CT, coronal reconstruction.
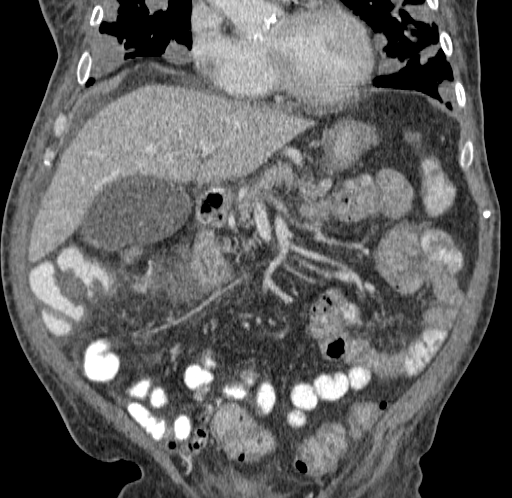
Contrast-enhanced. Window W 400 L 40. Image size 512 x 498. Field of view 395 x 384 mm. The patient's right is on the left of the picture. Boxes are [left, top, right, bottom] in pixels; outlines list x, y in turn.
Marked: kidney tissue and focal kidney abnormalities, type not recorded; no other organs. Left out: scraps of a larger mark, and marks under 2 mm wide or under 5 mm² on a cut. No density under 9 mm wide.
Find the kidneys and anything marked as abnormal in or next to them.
No right kidney tissue is outlined on this cut, only the focal lesion. The left kidney is not seen on this cut.
[{"finding": "focal lesion", "kidney": "right", "size": "17 x 8 mm", "location": "[123, 248, 145, 262]"},
{"finding": "focal lesion", "kidney": "right", "notes": "seen only at its margin on this cut", "location": "[136, 277, 158, 293]"}]